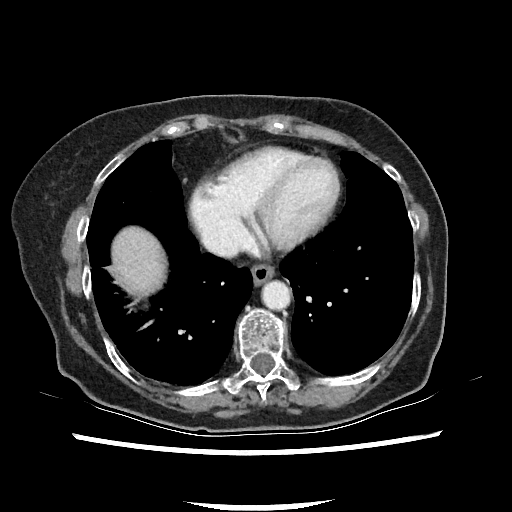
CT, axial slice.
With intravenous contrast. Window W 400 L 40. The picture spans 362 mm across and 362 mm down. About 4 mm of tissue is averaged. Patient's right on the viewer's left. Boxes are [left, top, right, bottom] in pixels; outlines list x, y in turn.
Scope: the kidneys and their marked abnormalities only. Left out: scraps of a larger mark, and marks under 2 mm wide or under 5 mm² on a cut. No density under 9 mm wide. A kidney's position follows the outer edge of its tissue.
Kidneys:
No kidney is on this slice, which lies about 7 cm above the level of the kidneys.